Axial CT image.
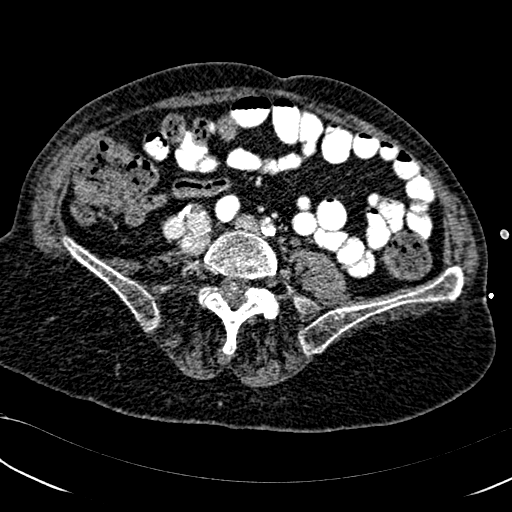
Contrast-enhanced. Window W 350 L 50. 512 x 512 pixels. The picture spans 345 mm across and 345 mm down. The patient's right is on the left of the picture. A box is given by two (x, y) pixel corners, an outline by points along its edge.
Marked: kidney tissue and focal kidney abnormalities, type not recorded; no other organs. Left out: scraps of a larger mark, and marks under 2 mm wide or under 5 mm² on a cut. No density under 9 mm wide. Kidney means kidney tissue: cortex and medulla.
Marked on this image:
No kidney is on this slice, which lies about 5 cm below the level of the kidney.